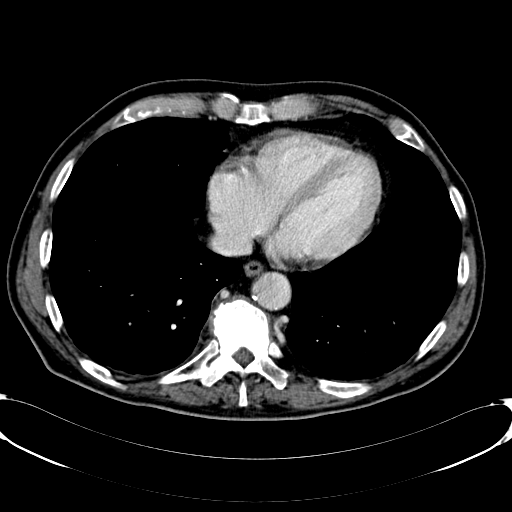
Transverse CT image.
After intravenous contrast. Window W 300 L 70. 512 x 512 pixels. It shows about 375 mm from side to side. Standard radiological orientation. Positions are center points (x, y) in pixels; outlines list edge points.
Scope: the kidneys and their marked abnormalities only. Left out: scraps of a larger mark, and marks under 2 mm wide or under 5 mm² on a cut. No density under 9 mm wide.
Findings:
No kidney is on this slice, which lies about 8 cm above the level of the kidneys.